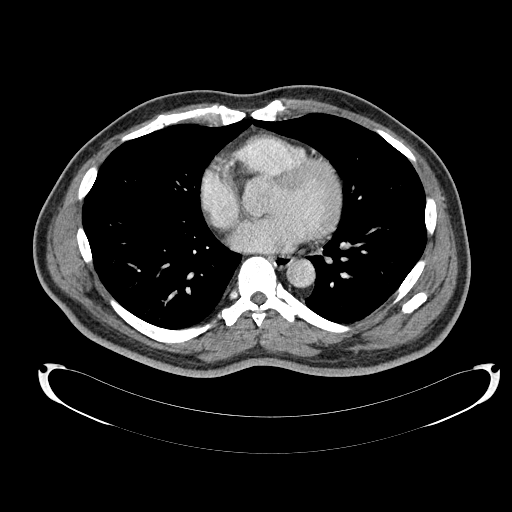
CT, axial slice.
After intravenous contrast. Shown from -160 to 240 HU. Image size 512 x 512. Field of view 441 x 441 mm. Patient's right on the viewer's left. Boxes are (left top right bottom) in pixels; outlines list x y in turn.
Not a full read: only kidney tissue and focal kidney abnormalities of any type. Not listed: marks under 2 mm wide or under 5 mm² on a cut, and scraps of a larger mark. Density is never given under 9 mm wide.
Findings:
No kidney is on this slice, which lies roughly 9 cm above the level of the kidneys.